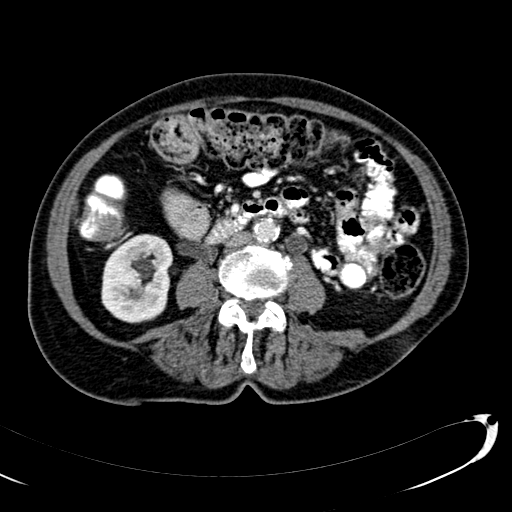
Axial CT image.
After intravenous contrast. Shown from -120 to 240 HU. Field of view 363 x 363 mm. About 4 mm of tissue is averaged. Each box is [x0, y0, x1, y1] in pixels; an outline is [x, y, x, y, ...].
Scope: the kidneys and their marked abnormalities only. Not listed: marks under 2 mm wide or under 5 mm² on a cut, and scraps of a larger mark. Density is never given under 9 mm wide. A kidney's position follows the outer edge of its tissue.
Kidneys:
Right kidney [99, 232, 175, 325]. The left kidney is not seen on this cut.
The right kidney shows no marked focal abnormality here.